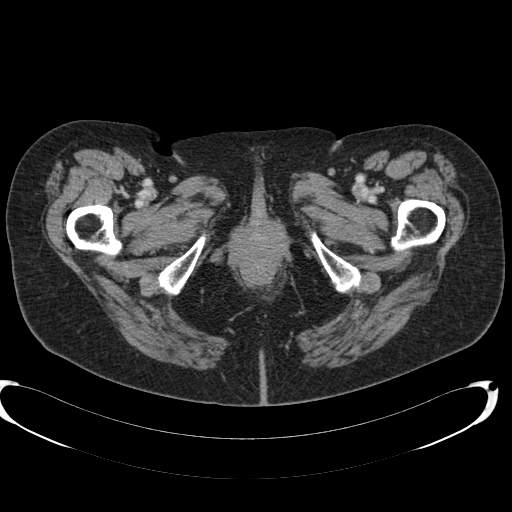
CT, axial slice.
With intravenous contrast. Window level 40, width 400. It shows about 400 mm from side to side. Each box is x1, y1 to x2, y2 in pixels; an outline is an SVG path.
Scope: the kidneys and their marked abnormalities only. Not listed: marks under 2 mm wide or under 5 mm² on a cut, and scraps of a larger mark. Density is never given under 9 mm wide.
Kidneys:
The slice lies below the level of the kidneys, by roughly 20 cm; no kidney tissue is cut.